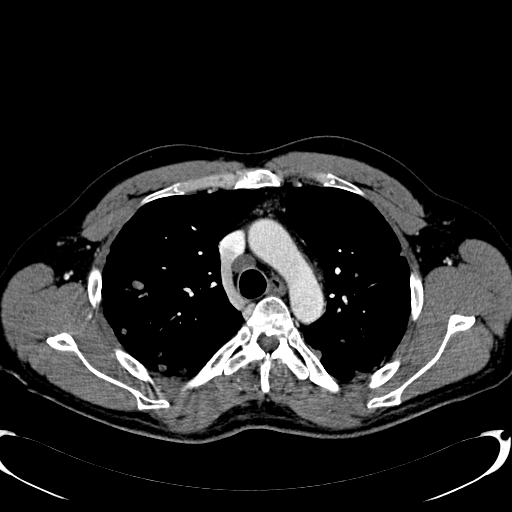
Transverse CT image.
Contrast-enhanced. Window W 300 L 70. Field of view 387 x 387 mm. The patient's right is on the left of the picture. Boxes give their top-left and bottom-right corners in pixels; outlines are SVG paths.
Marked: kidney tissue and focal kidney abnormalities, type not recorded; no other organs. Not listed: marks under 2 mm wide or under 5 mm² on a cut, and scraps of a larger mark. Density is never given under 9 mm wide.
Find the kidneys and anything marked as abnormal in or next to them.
This slice is about 17 cm above the level of the kidney and shows no kidney.